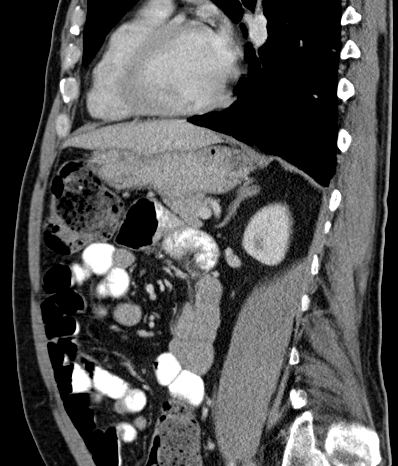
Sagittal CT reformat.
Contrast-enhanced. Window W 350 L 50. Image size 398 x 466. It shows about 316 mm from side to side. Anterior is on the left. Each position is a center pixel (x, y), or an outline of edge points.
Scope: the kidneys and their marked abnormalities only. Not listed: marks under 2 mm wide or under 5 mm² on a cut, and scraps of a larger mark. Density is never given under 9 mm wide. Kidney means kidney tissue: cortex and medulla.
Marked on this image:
Left kidney tissue: outline (269, 205) (283, 206) (288, 209) (291, 213) (291, 218) (289, 221) (290, 242) (285, 250) (285, 255) (282, 258) (282, 260) (277, 265) (274, 266) (263, 264) (252, 257) (246, 251) (242, 244) (247, 224) (260, 209).
No focal abnormality is marked in the left kidney on this image.